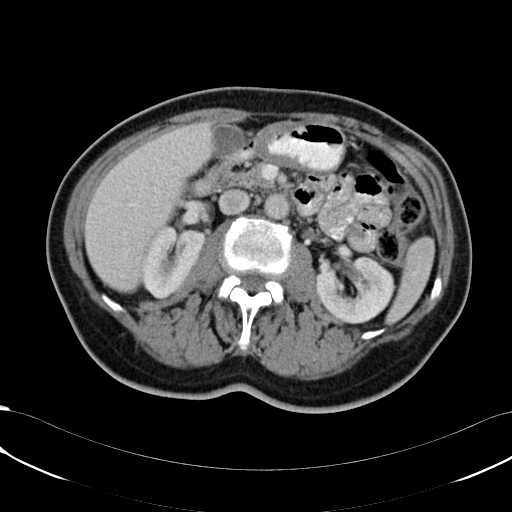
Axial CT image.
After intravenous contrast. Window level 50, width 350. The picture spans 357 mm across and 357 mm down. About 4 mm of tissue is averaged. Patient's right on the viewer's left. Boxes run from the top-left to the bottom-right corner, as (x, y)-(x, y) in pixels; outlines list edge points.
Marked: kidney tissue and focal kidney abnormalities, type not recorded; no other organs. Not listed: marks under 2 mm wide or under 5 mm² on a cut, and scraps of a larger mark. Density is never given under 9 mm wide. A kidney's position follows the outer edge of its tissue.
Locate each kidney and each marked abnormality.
Right kidney tissue: outline (166, 227) (174, 229) (176, 232) (176, 237) (178, 240) (179, 237) (185, 231) (196, 231) (204, 234) (204, 242) (202, 243) (201, 251) (199, 252) (194, 267) (192, 268) (191, 274) (186, 279) (185, 283) (180, 285) (174, 293) (170, 294) (168, 297) (155, 298) (156, 297) (153, 296) (150, 291) (146, 290) (145, 287) (145, 282) (143, 281) (143, 261) (145, 260) (149, 247) (151, 246) (152, 241) (155, 239) (156, 235) (163, 228); the slice crosses its upper pole. Left kidney tissue: outline (359, 258) (370, 258) (371, 260) (379, 262) (385, 270) (390, 272) (390, 274) (393, 277) (394, 283) (393, 295) (390, 299) (389, 304) (376, 317) (372, 318) (366, 323) (346, 323) (345, 321) (340, 320) (332, 313) (330, 313) (324, 302) (321, 300) (320, 295) (318, 294) (318, 275) (321, 272) (334, 272) (338, 280) (338, 289) (341, 290) (341, 293) (346, 295) (347, 297) (355, 298) (361, 291) (361, 286) (358, 279) (352, 272) (354, 270) (354, 262).
No focal lesion is recorded in the right kidney on this cut.